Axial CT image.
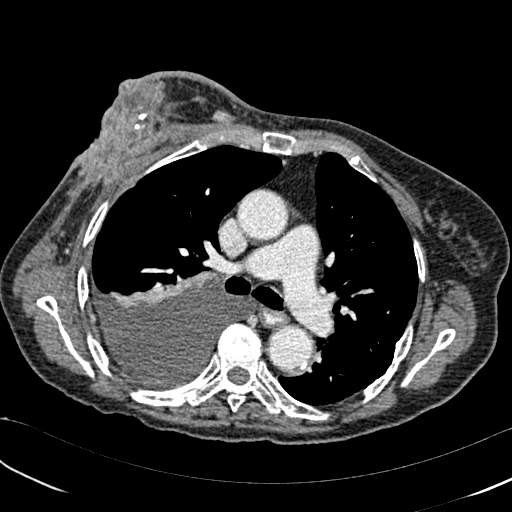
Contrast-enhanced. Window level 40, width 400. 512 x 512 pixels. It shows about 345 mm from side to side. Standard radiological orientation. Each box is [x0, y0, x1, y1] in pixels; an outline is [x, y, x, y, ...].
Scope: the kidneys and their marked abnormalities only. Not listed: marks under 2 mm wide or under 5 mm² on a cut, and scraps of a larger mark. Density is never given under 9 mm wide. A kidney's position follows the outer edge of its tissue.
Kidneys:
No kidney is on this slice, which lies roughly 14 cm above the level of the kidney.